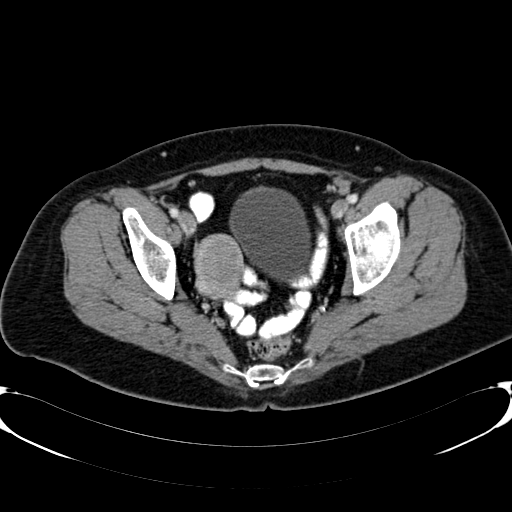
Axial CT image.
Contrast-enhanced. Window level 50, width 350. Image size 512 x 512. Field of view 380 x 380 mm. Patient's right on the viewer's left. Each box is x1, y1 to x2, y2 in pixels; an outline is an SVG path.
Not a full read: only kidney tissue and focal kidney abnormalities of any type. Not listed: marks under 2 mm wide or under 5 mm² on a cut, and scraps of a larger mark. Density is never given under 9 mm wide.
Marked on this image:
This slice is about 12 cm below the level of the kidney and shows no kidney.